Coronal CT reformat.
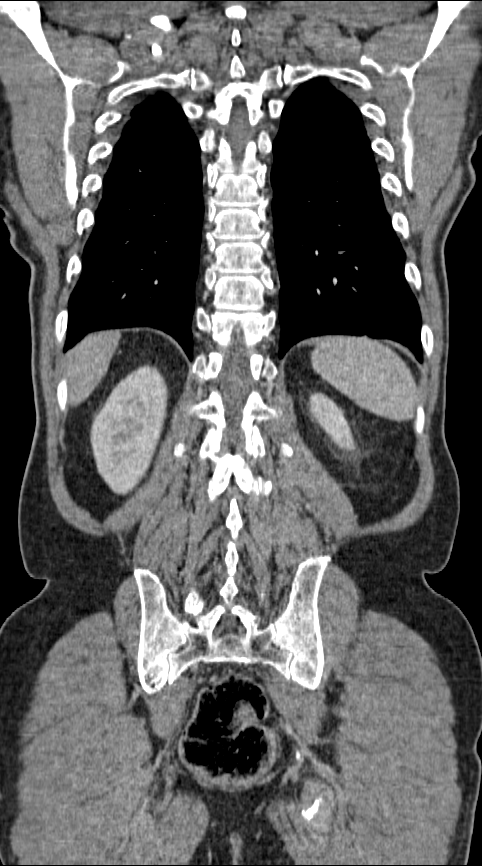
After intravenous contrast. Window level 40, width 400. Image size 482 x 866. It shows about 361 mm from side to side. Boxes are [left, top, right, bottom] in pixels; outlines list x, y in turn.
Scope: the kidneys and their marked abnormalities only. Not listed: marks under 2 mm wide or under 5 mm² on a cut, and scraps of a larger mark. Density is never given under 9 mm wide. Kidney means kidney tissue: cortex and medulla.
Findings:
Right kidney tissue: [89, 363, 170, 497]. The left renal parenchyma is at [308, 391, 354, 449].
No focal abnormality is marked in either kidney on this image.